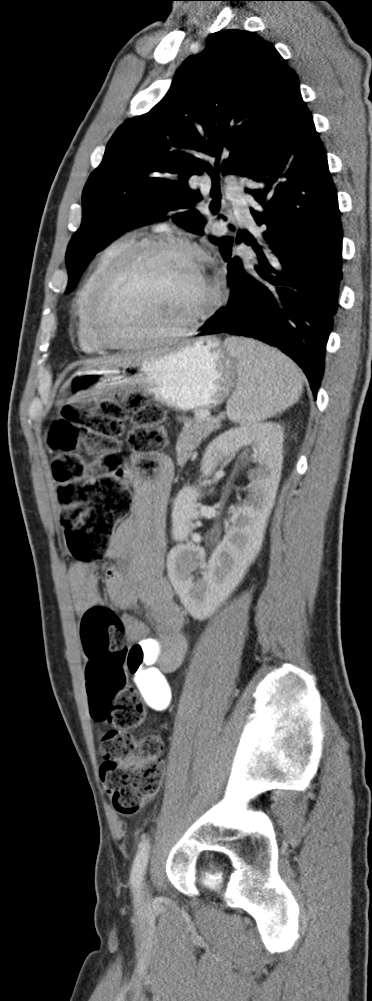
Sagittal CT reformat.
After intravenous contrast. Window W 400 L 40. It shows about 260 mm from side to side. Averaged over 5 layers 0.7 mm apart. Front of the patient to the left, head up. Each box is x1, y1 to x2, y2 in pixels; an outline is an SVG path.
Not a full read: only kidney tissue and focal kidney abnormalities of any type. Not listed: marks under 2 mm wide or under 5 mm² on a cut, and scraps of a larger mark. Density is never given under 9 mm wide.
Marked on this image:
Left kidney x1=165 y1=420 x2=287 y2=622.
The left kidney shows no marked focal lesion here.